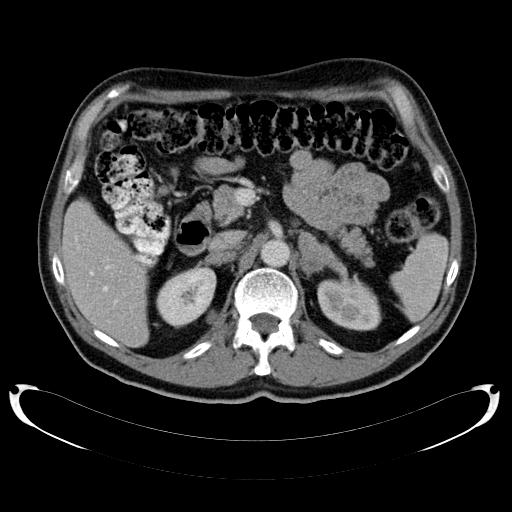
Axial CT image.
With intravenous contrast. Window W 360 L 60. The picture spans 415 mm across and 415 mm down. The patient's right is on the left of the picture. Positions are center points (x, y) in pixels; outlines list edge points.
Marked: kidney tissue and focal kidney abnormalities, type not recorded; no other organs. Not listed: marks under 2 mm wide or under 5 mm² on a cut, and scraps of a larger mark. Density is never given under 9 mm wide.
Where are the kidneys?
Right kidney tissue: outline (196, 268) (212, 270) (214, 271) (216, 276) (216, 288) (215, 292) (213, 293) (210, 305) (199, 317) (197, 317) (195, 320) (191, 322) (186, 323) (188, 324) (171, 325) (169, 322) (165, 320) (164, 316) (159, 311) (159, 293) (169, 280) (174, 278) (175, 276) (185, 273) (186, 271), at the level of its upper pole. Left kidney tissue: outline (324, 281) (334, 281) (335, 283) (347, 283) (348, 281) (351, 283) (353, 283) (354, 281) (357, 281) (361, 285) (365, 286) (373, 294) (376, 302) (378, 303) (380, 313) (380, 321) (378, 326) (372, 330) (357, 331) (355, 329) (339, 326) (338, 324) (329, 320) (322, 312) (320, 303) (318, 302) (318, 287), at the level of its upper pole.
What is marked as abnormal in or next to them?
No focal lesion is recorded in either kidney on this cut.